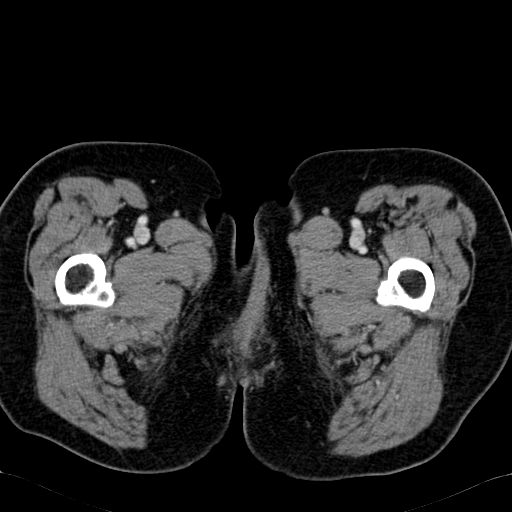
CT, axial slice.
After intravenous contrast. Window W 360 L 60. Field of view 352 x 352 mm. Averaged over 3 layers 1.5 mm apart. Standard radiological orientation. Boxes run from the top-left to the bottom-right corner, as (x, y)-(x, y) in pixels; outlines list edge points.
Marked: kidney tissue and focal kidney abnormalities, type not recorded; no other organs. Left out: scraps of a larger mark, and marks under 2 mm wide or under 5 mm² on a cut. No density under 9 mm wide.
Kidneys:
This slice is roughly 23 cm below the level of the kidney and shows no kidney.